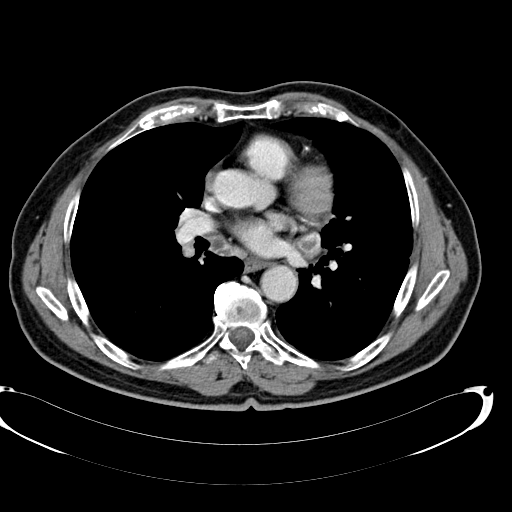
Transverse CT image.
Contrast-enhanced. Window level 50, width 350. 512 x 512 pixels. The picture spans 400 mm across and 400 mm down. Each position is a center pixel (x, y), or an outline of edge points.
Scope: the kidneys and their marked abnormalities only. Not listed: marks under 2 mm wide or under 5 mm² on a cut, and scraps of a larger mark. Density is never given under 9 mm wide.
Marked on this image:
No kidney is on this slice, which lies about 15 cm above the level of the kidney.